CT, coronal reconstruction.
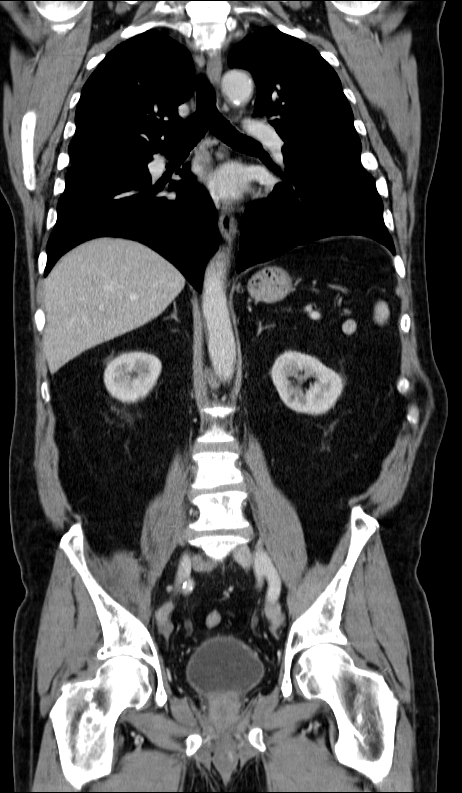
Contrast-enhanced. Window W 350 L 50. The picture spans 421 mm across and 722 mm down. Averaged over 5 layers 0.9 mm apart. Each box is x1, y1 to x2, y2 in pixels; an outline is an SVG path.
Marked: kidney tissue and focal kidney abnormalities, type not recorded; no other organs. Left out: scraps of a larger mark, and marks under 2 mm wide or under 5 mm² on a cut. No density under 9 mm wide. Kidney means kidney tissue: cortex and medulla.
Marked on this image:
Right kidney tissue: outline M128 351H142L153 354L161 362V372L153 388L143 398L135 402L127 403L120 401L108 392L103 382V375L108 363L112 359H114L119 353H125Z. Left kidney tissue: outline M289 350L298 351L314 357L321 361L325 366L335 371L341 377L343 383L342 389L336 403L330 410L319 415H308L300 412H295L283 402L279 392L274 385L271 376V370L278 356Z.
[{"finding": "lesion", "kidney": "left", "notes": "only its edge is cut here", "location": "x1=289 y1=395 x2=295 y2=401"}]
The right kidney shows no marked lesion here.